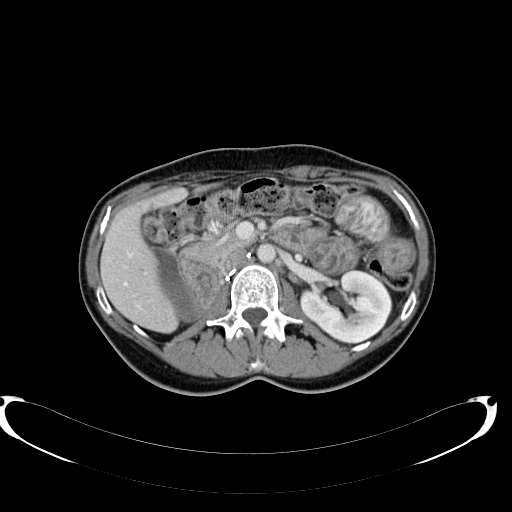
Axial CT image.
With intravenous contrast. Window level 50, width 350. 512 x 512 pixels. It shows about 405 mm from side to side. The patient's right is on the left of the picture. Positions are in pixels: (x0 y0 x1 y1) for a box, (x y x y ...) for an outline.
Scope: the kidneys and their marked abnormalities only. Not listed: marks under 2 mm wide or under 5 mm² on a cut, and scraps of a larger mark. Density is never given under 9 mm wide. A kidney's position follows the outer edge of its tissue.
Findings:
The right kidney is absent. Left kidney tissue: outline (349 272 364 273 380 281 391 299 389 316 381 329 372 337 362 342 356 343 345 342 333 337 326 332 317 322 307 316 302 307 302 296 305 292 310 291 323 301 327 299 332 308 336 307 341 311 345 319 347 319 349 314 356 313 358 311 355 308 355 305 361 297 355 292 345 291 341 284 342 277); the slice crosses its middle third.
The left kidney shows no marked lesion here.